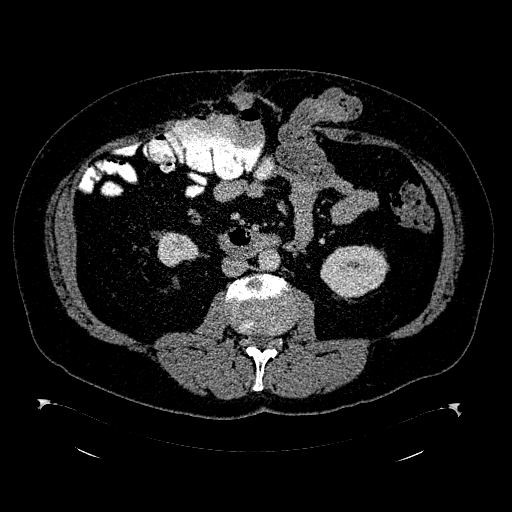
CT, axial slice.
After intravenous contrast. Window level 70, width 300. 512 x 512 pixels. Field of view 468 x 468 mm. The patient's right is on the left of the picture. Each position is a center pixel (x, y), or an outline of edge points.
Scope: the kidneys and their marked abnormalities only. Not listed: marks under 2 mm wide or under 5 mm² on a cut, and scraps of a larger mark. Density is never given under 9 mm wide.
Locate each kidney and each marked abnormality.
Right kidney tissue: outline (169, 232) (176, 232) (182, 234) (191, 240) (196, 245) (198, 255) (194, 259) (185, 260) (173, 267) (163, 265) (157, 257) (158, 244) (160, 238) (165, 233), at the level of its lower pole. Left kidney tissue: outline (349, 246) (373, 247) (385, 257) (389, 272) (379, 288) (372, 292) (362, 295) (337, 295) (321, 279) (320, 270) (329, 255) (337, 249), cut through its lower pole.
No focal abnormality is marked in either kidney on this image.